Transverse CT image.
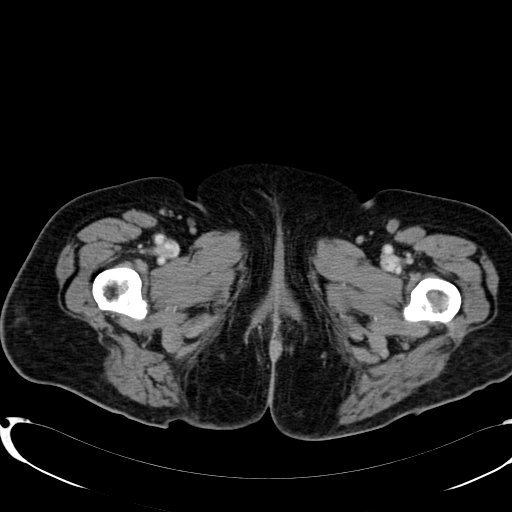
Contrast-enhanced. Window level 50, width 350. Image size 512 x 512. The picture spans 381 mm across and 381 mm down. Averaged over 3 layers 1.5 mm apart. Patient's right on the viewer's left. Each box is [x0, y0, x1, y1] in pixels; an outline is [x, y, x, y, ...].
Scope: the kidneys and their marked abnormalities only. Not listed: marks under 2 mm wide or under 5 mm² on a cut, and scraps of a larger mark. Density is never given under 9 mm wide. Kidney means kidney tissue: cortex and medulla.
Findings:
This slice is roughly 22 cm below the level of the kidneys and shows no kidney.